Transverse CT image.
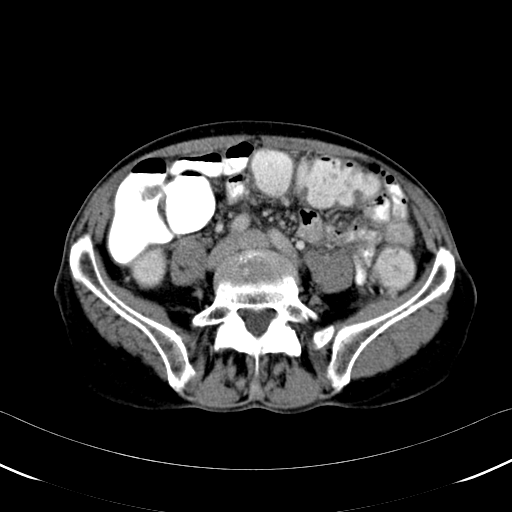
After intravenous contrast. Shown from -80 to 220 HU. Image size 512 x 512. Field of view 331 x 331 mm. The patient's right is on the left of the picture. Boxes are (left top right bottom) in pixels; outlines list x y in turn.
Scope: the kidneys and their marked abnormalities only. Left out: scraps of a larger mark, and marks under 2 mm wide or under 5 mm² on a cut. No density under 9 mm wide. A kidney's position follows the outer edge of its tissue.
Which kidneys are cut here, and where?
The right renal parenchyma is at (131 247 169 290), cut through its lower third. No left kidney on this image.
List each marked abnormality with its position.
No focal lesion is recorded in the right kidney on this cut.